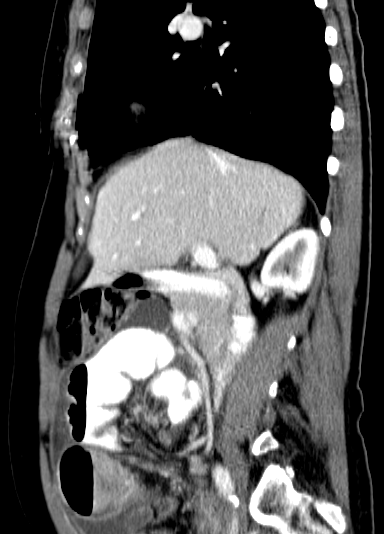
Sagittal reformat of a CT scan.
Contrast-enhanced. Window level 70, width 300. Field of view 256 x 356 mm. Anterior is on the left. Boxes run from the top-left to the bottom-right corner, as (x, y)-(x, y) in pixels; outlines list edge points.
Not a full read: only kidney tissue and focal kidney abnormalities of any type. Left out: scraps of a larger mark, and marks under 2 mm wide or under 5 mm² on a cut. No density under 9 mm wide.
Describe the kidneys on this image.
Right kidney tissue: (260, 225)-(319, 294).
The right kidney shows no marked focal abnormality here.